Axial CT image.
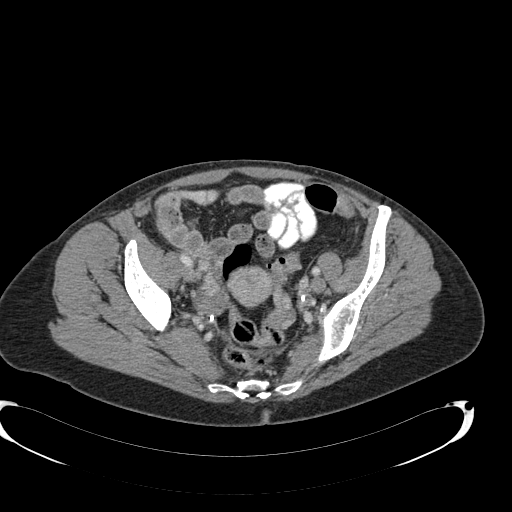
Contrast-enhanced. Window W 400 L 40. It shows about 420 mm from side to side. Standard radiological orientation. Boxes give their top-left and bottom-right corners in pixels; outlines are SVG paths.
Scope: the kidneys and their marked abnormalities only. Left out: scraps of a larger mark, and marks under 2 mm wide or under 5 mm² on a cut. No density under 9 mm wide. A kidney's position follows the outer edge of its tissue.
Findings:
This slice is roughly 12 cm below the level of the kidneys and shows no kidney.